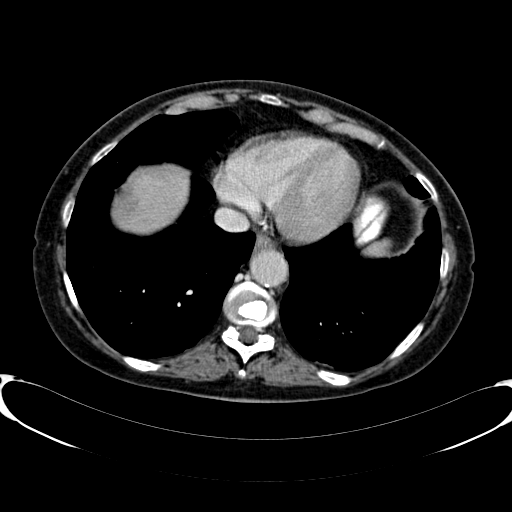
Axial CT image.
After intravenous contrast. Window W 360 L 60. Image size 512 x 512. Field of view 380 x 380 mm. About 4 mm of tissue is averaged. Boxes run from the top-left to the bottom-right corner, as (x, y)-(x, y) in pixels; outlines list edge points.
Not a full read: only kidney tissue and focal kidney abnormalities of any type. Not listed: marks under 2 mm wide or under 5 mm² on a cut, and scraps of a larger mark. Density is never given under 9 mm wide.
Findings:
The slice lies above the level of the kidney, by roughly 9 cm; no kidney tissue is cut.